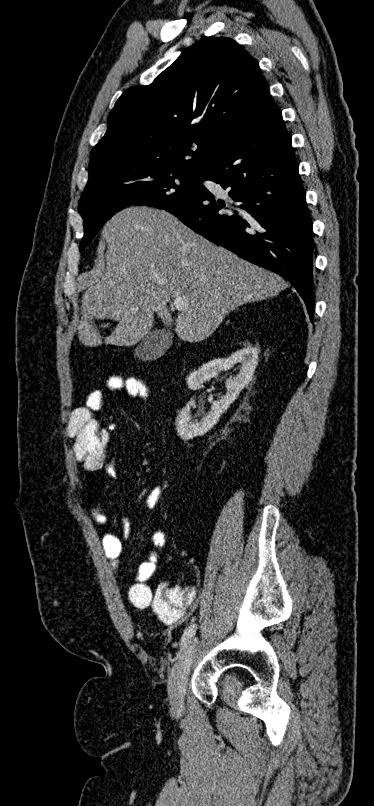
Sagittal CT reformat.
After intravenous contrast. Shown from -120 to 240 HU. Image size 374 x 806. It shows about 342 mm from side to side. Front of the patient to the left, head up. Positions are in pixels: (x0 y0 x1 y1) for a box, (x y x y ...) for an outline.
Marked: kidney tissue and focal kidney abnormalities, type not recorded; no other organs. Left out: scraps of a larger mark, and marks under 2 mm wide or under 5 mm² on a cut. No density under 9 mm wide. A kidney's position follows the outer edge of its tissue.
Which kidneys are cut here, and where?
Right kidney (174 343 260 442).
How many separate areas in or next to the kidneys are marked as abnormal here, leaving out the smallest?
None.
No focal abnormality is marked in the right kidney on this image.